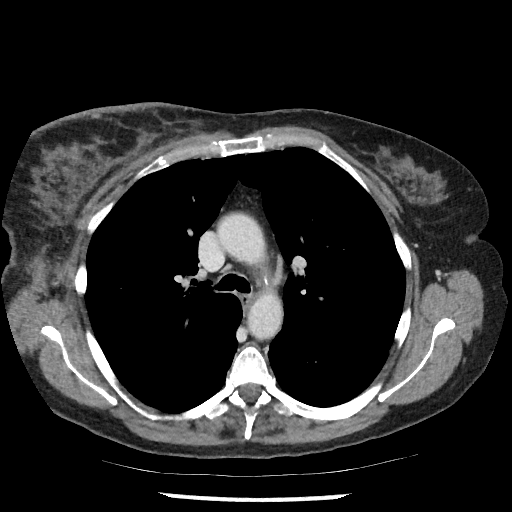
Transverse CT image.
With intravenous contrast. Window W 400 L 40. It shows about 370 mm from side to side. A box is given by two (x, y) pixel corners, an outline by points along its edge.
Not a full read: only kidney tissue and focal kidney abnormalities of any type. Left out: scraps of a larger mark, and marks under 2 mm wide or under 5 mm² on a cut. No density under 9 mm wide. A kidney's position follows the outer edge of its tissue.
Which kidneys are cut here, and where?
This slice is about 18 cm above the level of the kidneys and shows no kidney.
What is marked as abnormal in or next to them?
None.